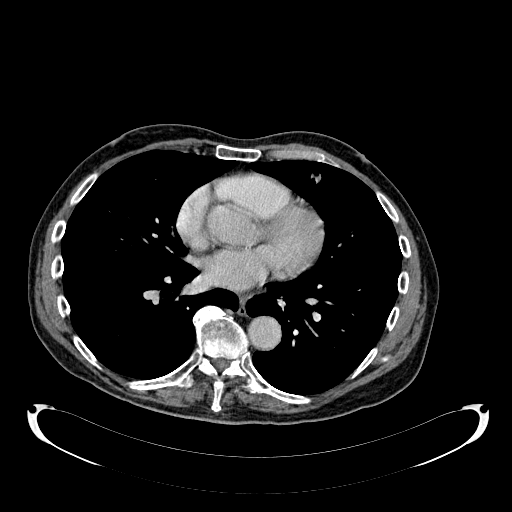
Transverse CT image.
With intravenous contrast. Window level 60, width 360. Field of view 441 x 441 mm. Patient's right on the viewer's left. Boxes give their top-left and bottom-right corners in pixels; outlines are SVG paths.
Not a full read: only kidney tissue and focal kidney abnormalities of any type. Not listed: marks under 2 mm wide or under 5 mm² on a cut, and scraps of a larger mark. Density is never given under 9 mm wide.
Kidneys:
The slice lies above the level of the kidneys, by about 9 cm; no kidney tissue is cut.